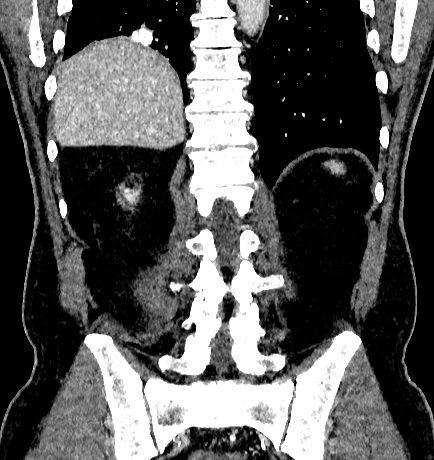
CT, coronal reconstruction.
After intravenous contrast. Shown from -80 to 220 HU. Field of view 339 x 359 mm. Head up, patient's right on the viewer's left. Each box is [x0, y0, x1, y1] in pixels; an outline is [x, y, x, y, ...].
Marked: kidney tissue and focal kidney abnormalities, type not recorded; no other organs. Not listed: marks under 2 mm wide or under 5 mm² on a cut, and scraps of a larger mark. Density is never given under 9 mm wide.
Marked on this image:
Right kidney tissue: [114, 171, 146, 211]. No left kidney on this image.
The right kidney shows no marked abnormality here.